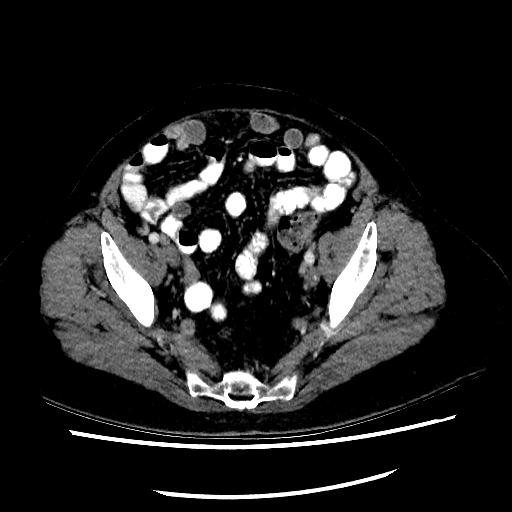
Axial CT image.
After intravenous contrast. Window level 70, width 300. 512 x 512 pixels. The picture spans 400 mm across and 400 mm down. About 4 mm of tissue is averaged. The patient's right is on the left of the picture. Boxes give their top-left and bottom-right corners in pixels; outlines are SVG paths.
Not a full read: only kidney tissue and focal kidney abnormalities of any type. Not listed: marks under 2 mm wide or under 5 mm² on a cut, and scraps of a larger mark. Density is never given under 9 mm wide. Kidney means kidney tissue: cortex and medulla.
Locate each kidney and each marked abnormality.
No kidney is on this slice, which lies about 9 cm below the level of the kidneys.